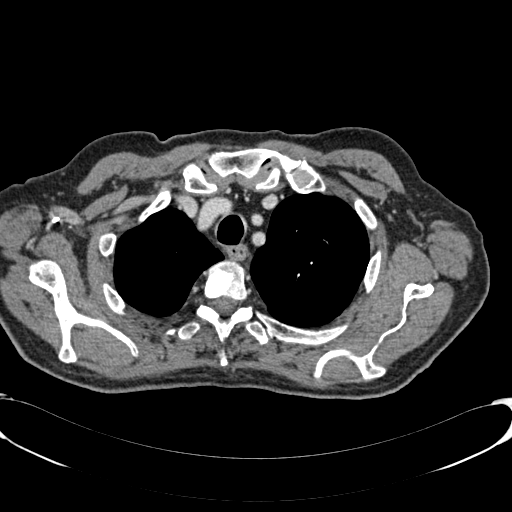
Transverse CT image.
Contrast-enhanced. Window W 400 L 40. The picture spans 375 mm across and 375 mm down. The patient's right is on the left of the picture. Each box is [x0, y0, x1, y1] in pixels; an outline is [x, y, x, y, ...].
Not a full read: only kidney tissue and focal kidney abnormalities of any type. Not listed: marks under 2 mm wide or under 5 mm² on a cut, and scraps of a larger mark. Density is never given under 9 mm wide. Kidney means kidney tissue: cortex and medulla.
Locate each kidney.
This slice is about 24 cm above the level of the kidneys and shows no kidney.
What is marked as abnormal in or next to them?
None.